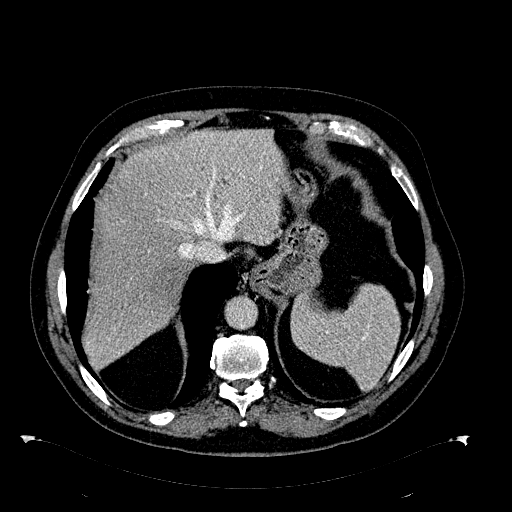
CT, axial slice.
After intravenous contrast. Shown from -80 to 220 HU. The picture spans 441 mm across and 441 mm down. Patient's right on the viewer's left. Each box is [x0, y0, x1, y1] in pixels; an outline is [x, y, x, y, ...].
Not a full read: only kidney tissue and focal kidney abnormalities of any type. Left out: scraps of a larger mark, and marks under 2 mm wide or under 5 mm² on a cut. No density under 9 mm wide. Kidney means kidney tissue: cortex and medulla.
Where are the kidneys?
The slice lies above the level of the kidneys, by less than 3 cm; no kidney tissue is cut.
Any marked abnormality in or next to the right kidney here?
No.
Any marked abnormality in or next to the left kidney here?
No.